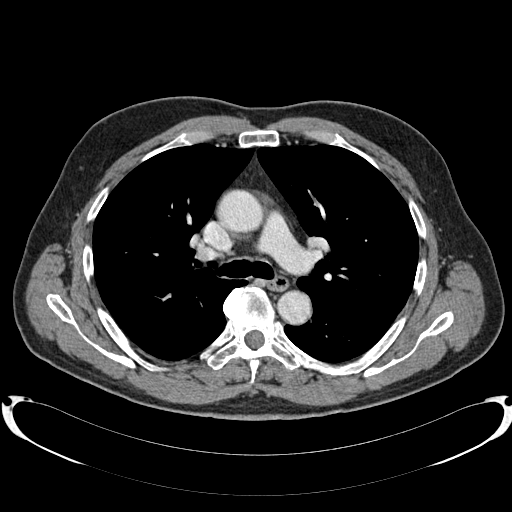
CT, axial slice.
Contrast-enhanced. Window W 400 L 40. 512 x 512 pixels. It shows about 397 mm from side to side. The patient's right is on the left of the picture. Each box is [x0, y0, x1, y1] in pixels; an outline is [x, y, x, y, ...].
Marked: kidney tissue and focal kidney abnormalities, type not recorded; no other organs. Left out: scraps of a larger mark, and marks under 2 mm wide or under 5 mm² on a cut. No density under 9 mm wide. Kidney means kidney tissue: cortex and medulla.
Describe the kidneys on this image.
The slice lies above the level of the kidneys, by roughly 18 cm; no kidney tissue is cut.